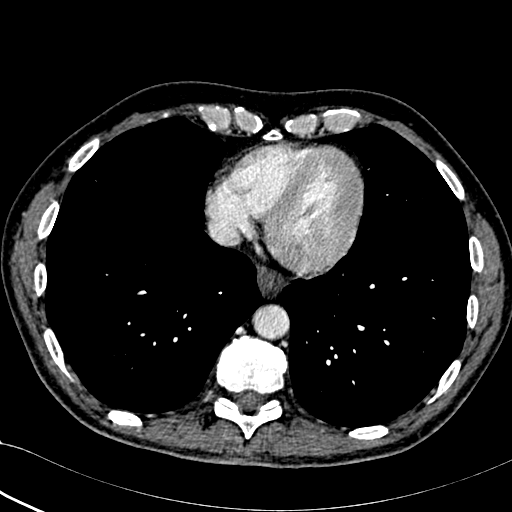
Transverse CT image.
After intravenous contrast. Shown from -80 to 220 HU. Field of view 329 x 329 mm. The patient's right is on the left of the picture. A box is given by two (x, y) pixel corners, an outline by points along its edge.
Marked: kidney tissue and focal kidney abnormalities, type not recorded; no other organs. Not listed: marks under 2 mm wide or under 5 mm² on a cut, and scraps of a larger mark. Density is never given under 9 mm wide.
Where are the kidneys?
The slice lies above the level of the kidney, by about 7 cm; no kidney tissue is cut.
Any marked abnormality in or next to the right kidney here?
No.
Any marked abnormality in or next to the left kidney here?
No.